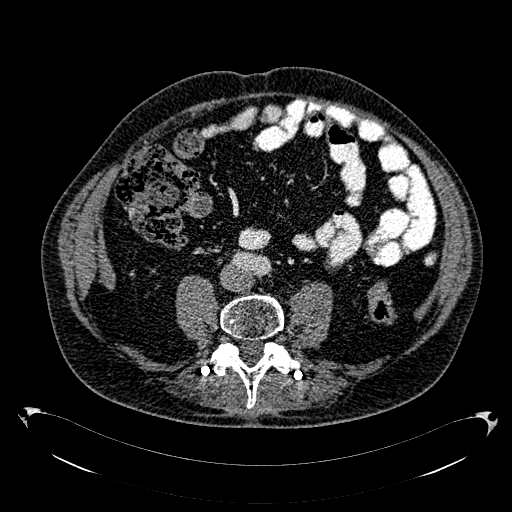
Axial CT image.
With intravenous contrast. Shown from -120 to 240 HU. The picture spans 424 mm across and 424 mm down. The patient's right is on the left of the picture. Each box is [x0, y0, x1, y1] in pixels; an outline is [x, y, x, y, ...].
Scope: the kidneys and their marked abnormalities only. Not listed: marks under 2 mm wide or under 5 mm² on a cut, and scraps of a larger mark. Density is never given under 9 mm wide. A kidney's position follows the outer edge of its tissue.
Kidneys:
No kidney is on this slice, which lies roughly 3 cm below the level of the kidney.